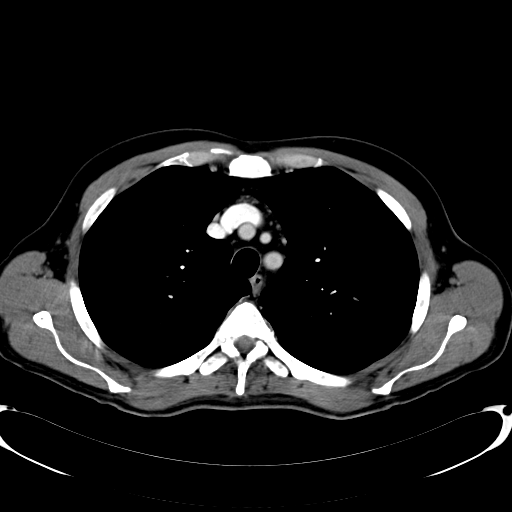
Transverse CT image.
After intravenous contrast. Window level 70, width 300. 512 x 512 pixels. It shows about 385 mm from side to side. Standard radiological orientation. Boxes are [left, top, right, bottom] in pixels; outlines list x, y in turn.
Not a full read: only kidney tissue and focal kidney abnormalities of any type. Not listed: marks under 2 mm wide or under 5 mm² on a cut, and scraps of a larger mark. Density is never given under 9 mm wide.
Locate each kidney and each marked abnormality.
No kidney is on this slice, which lies roughly 24 cm above the level of the kidneys.